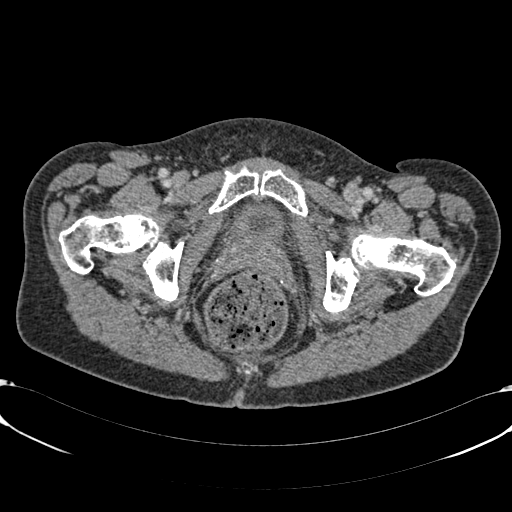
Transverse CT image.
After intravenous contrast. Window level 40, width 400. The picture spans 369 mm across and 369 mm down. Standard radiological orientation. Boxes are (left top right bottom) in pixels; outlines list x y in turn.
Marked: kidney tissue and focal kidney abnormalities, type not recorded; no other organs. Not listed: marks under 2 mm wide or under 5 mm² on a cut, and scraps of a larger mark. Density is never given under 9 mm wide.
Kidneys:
No kidney is on this slice, which lies roughly 18 cm below the level of the kidneys.